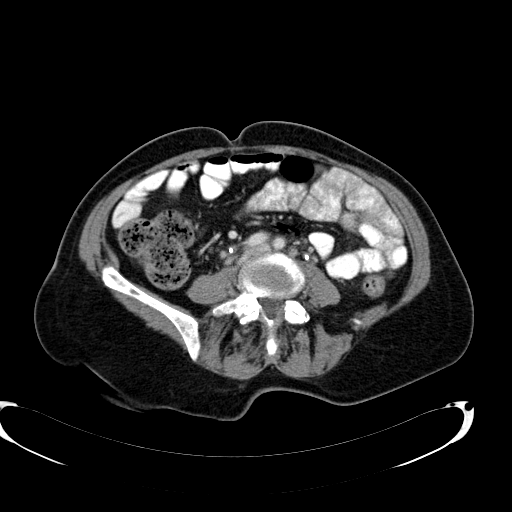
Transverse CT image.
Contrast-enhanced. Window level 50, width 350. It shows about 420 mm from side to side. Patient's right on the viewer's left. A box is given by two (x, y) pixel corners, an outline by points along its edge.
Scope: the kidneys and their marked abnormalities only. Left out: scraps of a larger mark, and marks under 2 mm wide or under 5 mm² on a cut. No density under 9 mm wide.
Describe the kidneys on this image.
This slice is roughly 4 cm below the level of the kidneys and shows no kidney.